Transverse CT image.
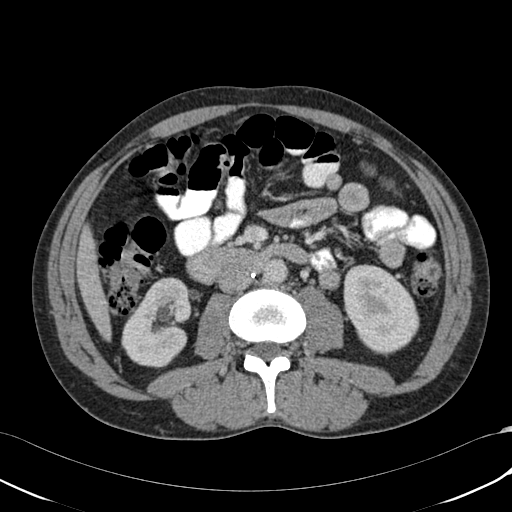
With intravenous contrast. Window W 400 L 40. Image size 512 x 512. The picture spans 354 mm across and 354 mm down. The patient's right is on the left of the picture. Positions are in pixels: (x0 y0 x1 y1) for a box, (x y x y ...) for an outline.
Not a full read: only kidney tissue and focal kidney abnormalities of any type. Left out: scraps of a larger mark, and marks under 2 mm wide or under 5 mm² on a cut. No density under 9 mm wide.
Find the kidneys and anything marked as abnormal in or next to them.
Right kidney (121 276 193 368). The left renal parenchyma is at (343 264 419 354), at the level of its lower pole.
Right renal focal abnormality, at (144 314 150 319); seen only at its margin on this cut.
No focal abnormality is recorded in the left kidney on this cut.